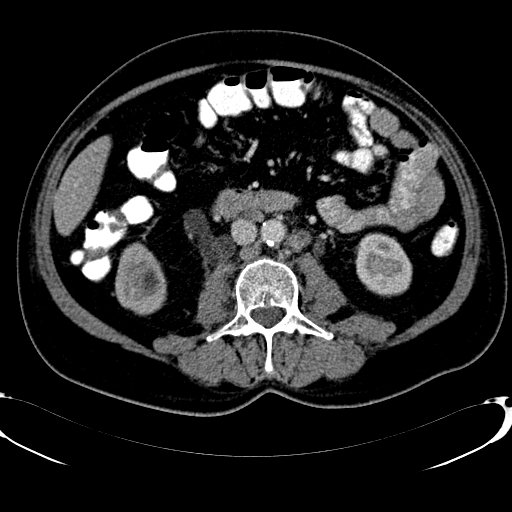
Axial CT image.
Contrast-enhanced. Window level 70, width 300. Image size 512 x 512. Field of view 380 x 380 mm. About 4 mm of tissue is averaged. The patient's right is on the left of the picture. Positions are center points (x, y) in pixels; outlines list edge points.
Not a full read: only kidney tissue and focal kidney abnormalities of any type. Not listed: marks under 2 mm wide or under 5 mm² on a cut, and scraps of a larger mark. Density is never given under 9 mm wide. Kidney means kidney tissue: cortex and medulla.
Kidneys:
Right kidney tissue: outline (138, 242) (140, 244) (145, 245) (158, 261) (166, 283) (165, 303) (157, 312) (151, 314) (139, 314) (132, 309) (123, 306) (116, 293) (116, 275) (118, 275) (120, 267) (120, 258) (124, 251) (130, 245) (135, 244); the slice crosses its lower third. Left kidney tissue: outline (375, 233) (385, 234) (386, 236) (395, 238) (397, 242) (400, 244) (400, 246) (403, 248) (403, 250) (406, 252) (408, 258) (412, 263) (412, 268) (414, 269) (414, 272) (412, 273) (411, 284) (408, 290) (405, 291) (403, 294) (393, 296) (381, 296) (375, 294) (374, 292) (368, 290) (358, 278) (356, 268) (358, 245) (360, 244) (362, 238) (367, 236) (368, 234), cut through its lower third.
No focal abnormality is recorded in either kidney on this cut.